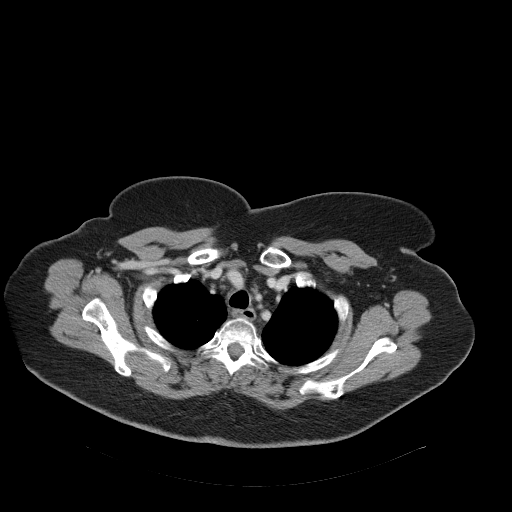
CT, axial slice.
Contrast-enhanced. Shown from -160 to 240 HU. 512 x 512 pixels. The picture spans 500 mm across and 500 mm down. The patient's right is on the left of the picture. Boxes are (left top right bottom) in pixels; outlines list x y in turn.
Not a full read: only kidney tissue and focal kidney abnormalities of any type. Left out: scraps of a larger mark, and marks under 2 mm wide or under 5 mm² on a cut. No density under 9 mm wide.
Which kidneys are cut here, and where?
The slice lies above the level of the kidneys, by roughly 22 cm; no kidney tissue is cut.
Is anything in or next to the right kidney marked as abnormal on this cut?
No.
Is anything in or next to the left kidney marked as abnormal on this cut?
No.